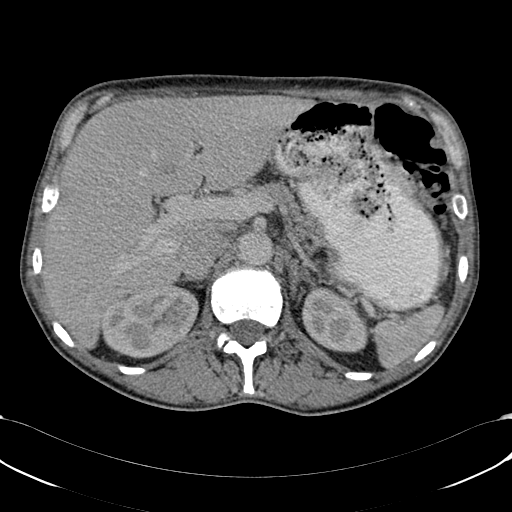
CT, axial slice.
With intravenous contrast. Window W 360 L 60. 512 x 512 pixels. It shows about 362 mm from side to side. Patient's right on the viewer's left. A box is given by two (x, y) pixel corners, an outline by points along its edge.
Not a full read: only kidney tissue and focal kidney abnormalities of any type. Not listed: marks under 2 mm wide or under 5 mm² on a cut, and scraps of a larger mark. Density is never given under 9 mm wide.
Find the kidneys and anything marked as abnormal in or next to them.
Right kidney tissue: outline (157, 287) (174, 287) (178, 289) (188, 290) (188, 292) (193, 295) (198, 301) (198, 312) (191, 329) (190, 326) (182, 340) (174, 346) (165, 350) (161, 354) (157, 354) (152, 357) (135, 358) (120, 353) (119, 351) (109, 345) (104, 338) (103, 318) (106, 311) (112, 304) (121, 299) (137, 295), at the level of its upper pole. Left kidney tissue: outline (316, 289) (324, 289) (339, 296) (348, 303) (362, 318) (366, 328) (366, 339) (364, 346) (359, 350) (361, 352) (339, 352) (326, 348) (314, 340) (309, 332) (306, 330) (306, 326) (303, 319) (303, 309) (307, 296) (310, 292), at the level of its upper pole.
No focal lesion is recorded in either kidney on this cut.